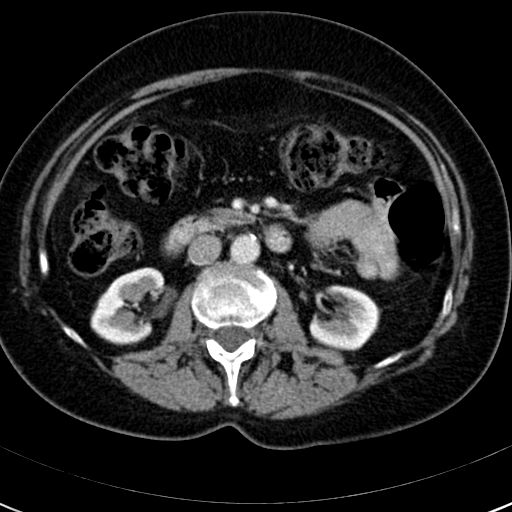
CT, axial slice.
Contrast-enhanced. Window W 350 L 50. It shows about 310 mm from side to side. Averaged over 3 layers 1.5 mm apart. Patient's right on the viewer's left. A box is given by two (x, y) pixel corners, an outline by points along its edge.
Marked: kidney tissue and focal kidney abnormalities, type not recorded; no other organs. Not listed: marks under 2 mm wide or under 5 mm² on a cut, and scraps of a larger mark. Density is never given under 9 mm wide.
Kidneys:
Right kidney tissue: (90, 266)-(165, 345). Left kidney (309, 283)-(381, 350).
No focal lesion is recorded in the right kidney on this cut.